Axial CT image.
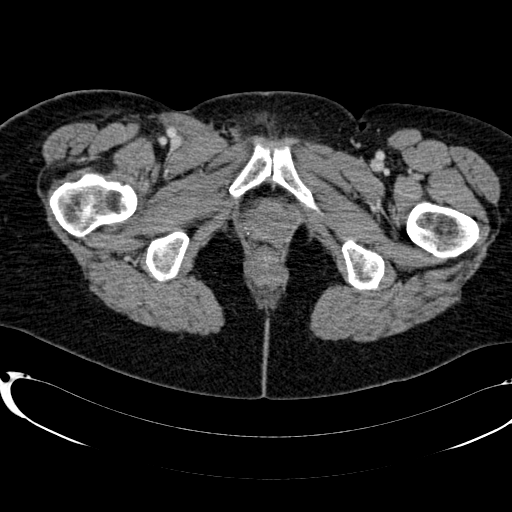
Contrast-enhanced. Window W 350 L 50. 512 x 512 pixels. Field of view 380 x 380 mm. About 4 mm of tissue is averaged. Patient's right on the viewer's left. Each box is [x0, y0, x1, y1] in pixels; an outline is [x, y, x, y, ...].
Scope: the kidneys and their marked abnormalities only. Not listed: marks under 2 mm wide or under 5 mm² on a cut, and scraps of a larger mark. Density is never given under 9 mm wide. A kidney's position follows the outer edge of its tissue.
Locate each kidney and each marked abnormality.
The slice lies below the level of the kidneys, by about 18 cm; no kidney tissue is cut.